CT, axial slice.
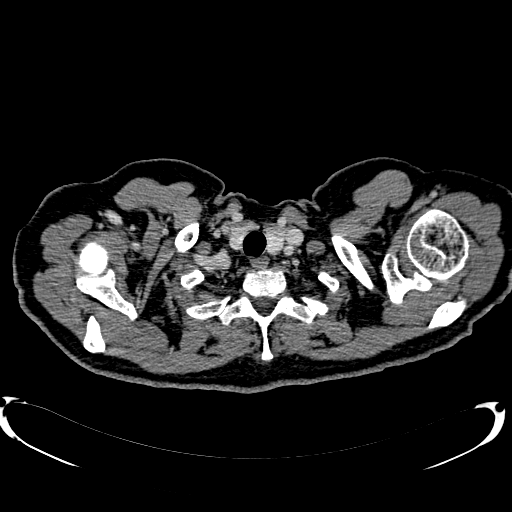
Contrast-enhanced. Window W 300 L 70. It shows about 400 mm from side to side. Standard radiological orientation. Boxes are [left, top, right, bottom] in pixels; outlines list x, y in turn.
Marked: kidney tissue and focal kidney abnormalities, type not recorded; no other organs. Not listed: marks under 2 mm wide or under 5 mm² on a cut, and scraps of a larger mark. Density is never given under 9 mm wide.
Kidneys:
This slice is roughly 23 cm above the level of the kidneys and shows no kidney.